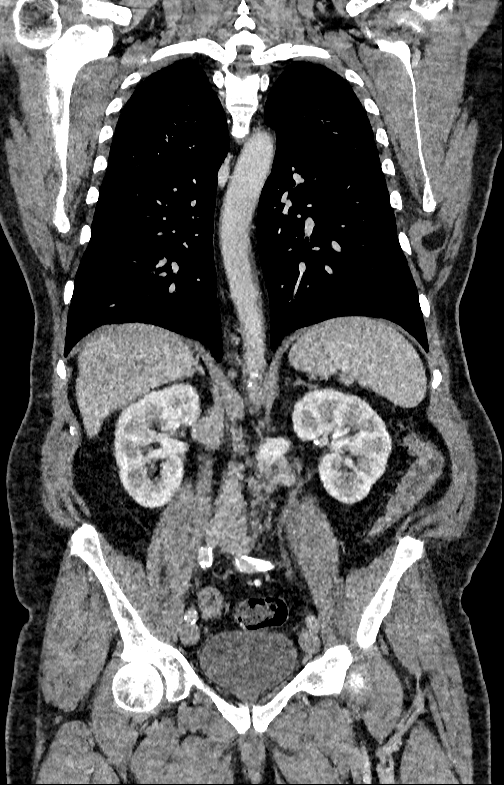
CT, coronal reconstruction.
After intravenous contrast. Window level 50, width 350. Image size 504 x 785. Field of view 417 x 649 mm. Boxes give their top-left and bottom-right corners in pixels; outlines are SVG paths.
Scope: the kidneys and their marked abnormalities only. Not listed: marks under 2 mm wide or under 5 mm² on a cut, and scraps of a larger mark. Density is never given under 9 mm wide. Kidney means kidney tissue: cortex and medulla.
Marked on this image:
The right renal parenchyma is at x1=113 y1=383 x2=202 y2=511. Left kidney x1=291 y1=388 x2=395 y2=507.
No focal abnormality is marked in either kidney on this image.